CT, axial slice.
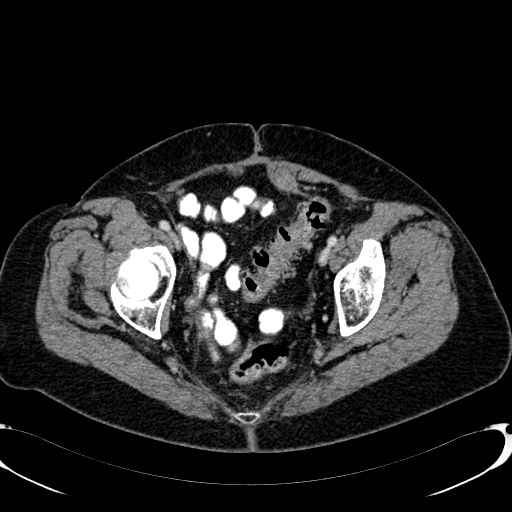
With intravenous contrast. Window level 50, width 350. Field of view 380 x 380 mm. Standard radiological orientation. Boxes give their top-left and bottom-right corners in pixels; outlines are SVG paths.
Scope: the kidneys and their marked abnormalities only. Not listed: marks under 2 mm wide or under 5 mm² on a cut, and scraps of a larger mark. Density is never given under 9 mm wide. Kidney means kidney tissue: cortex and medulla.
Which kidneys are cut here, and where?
The slice lies below the level of the kidneys, by about 13 cm; no kidney tissue is cut.
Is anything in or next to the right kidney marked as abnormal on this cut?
No.
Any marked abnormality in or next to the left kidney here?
No.